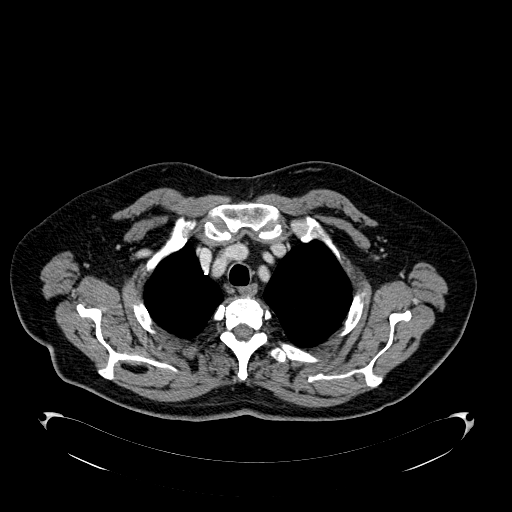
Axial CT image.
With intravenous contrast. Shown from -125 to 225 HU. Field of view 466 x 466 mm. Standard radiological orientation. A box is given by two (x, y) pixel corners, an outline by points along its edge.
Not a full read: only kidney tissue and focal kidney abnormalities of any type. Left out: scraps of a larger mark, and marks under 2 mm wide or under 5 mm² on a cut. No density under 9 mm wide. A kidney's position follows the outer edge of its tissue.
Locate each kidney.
The slice lies above the level of the kidneys, by about 27 cm; no kidney tissue is cut.
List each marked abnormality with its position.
None.